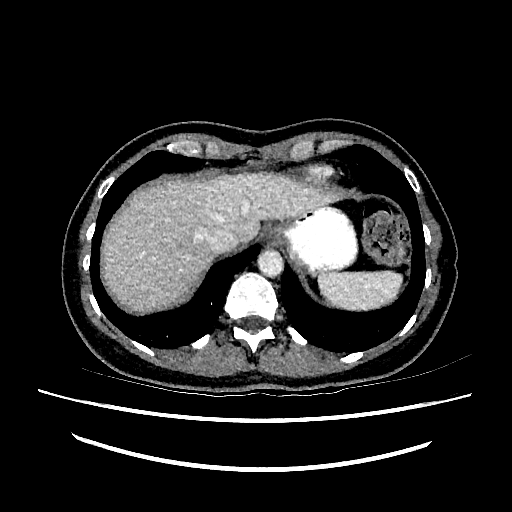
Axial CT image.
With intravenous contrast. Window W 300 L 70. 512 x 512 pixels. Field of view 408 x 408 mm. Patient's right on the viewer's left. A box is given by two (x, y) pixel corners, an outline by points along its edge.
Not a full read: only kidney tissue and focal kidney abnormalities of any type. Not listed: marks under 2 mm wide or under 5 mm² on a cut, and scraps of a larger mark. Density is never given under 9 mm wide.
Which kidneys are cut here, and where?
No kidney is on this slice, which lies less than 3 cm above the level of the kidneys.
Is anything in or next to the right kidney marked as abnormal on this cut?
No.
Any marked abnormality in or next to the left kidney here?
No.